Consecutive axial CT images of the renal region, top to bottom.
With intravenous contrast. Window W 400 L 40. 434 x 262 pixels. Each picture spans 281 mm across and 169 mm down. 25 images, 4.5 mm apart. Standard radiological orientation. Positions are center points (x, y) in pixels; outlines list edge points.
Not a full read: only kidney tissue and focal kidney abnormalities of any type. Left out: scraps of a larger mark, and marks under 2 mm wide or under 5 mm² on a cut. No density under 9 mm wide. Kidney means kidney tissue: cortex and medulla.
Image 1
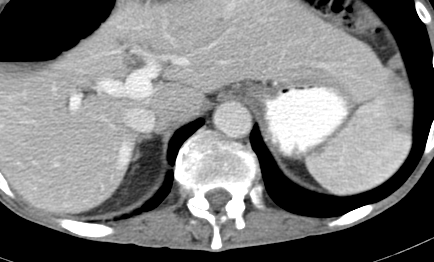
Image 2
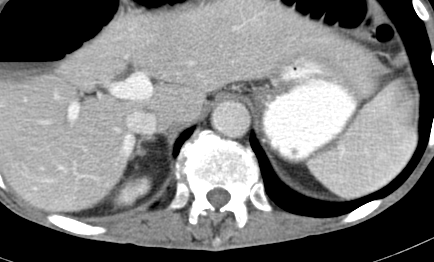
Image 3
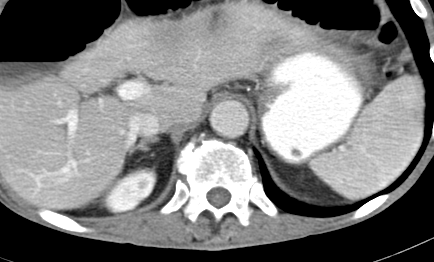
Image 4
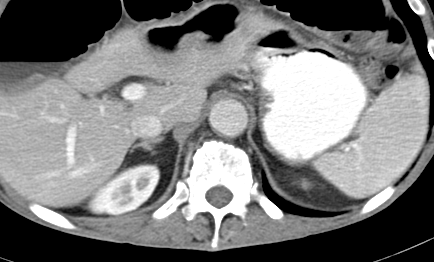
Right kidney: first seen on image 2. Images 1 to 4: no focal lesion recorded.
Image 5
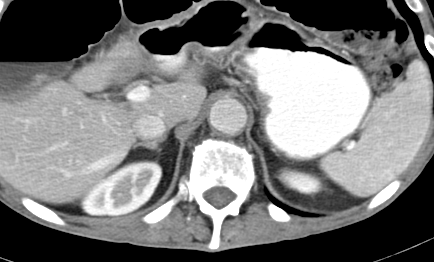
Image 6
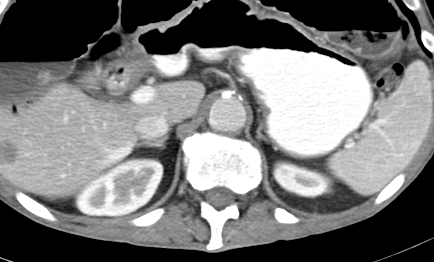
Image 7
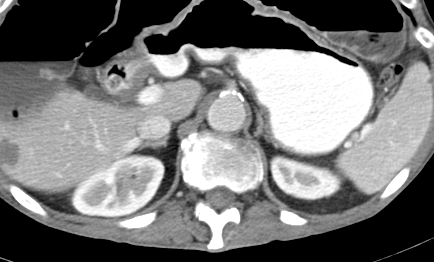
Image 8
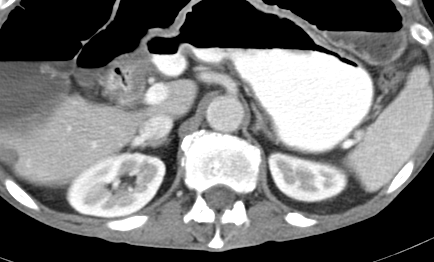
The left kidney comes into view on image 5. On image 8, right kidney center (116, 185) and left kidney center (307, 177). Images 5 to 8: no focal lesion recorded.
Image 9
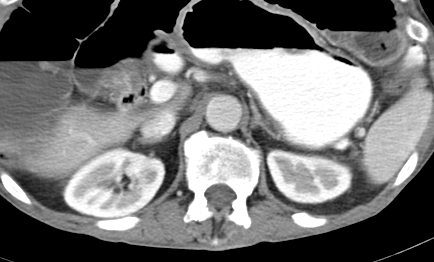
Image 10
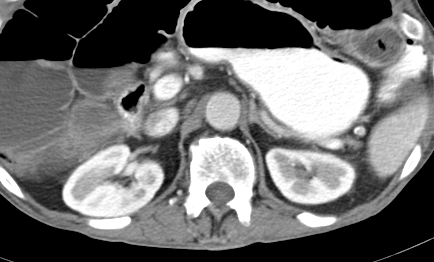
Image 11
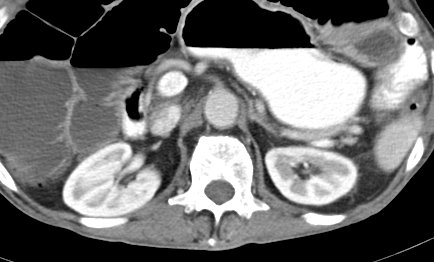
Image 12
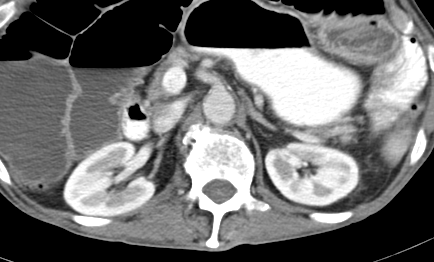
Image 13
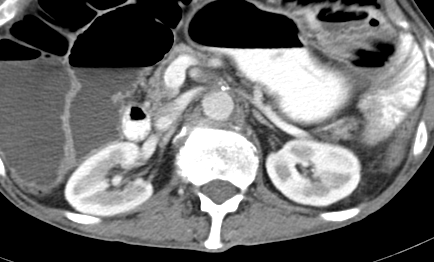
On image 13, right kidney center (108, 179) and left kidney center (312, 173). Images 9 to 13: no focal lesion recorded.
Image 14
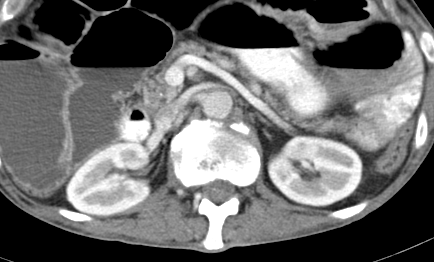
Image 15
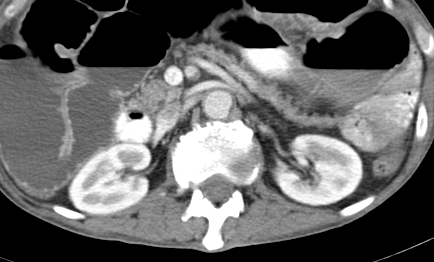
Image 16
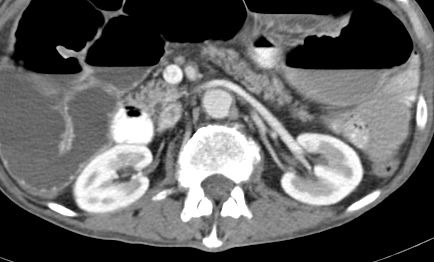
Image 15: right kidney center (110, 179) and left kidney center (318, 170). No focal lesion is marked on images 14 to 16.
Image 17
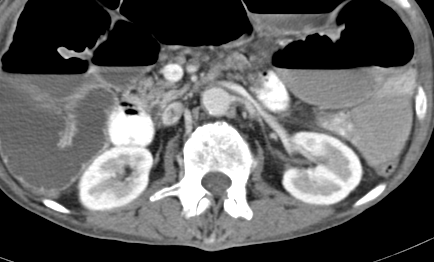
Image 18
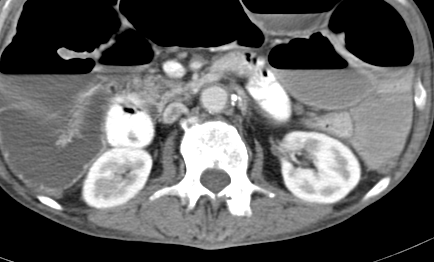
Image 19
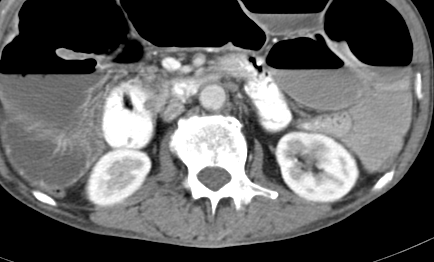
On image 18, right kidney center (118, 178) and left kidney center (320, 167). Images 17 to 19: no focal lesion recorded.
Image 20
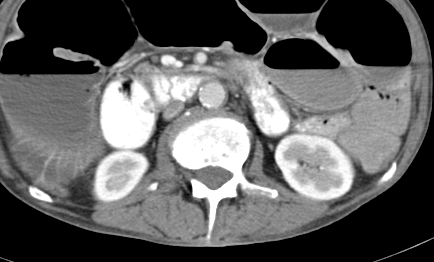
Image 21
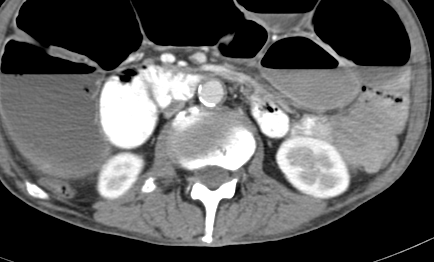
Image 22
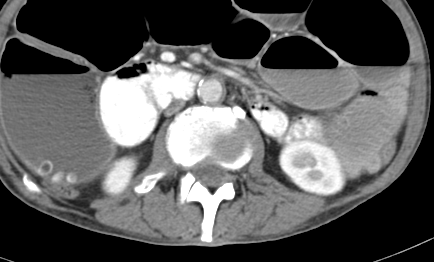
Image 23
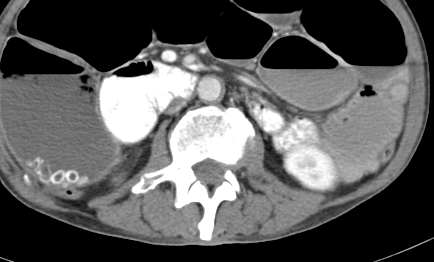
Image 23: left kidney center (311, 167). No focal lesion is marked on images 20 to 23. Right kidney: last seen on image 22.
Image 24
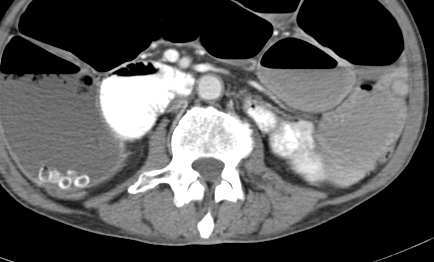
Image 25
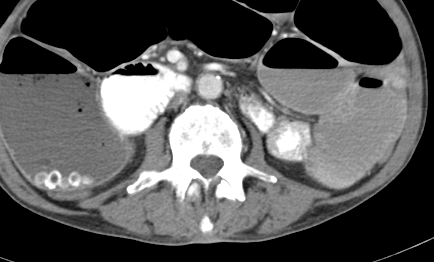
On image 24, left kidney center (308, 170). Images 24 to 25: no focal lesion recorded. The left kidney ends on image 24.
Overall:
The right kidney measures about 9.5 cm from pole to pole (tissue volume about 120 mL), with no marked focal lesions.
The left kidney measures about 9 cm from pole to pole (tissue volume about 110 mL), with no marked focal lesions.